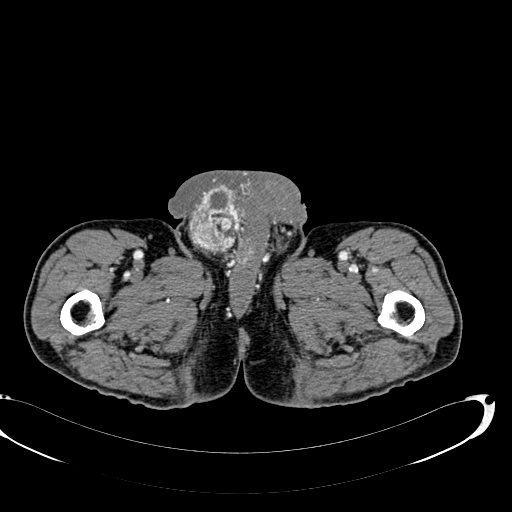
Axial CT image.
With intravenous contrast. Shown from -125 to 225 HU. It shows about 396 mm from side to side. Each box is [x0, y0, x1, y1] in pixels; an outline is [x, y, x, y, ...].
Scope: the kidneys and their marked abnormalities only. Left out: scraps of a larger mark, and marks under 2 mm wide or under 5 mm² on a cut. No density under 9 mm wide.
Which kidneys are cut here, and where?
No kidney is on this slice, which lies roughly 24 cm below the level of the kidney.
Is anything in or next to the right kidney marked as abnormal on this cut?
No.
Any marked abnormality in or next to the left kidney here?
No.